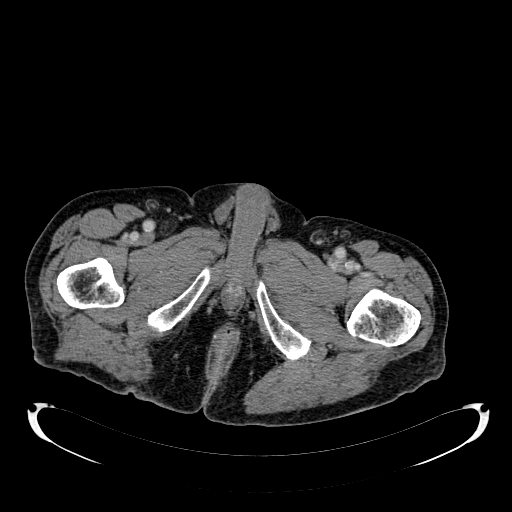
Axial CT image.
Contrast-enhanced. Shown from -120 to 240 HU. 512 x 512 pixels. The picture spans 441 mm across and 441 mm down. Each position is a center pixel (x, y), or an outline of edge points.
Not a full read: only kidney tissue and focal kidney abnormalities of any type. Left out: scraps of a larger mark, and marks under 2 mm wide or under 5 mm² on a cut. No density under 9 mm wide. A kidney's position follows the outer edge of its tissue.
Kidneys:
No kidney is on this slice, which lies about 19 cm below the level of the kidneys.